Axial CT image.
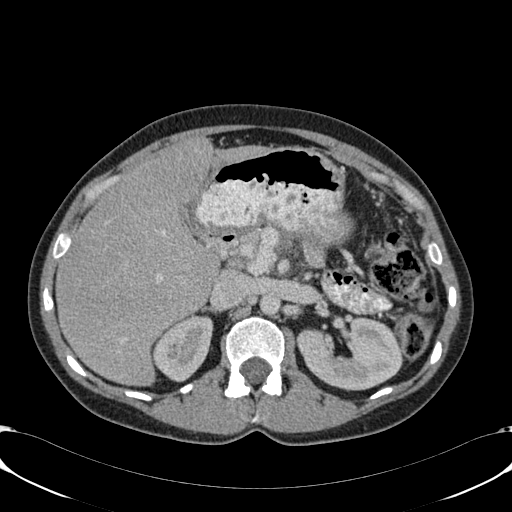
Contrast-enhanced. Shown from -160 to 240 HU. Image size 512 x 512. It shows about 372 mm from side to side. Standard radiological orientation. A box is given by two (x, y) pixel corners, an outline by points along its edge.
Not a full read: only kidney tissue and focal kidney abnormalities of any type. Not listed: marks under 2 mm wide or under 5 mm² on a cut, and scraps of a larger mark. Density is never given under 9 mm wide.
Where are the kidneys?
Right kidney (151, 315)-(215, 384), at the level of its upper third. Left kidney (295, 316)-(405, 393), cut through its middle third.
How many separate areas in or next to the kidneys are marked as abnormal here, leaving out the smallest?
None.
No focal abnormality is marked in either kidney on this image.